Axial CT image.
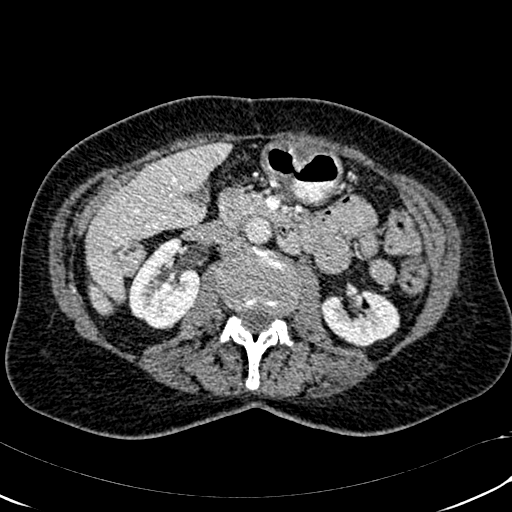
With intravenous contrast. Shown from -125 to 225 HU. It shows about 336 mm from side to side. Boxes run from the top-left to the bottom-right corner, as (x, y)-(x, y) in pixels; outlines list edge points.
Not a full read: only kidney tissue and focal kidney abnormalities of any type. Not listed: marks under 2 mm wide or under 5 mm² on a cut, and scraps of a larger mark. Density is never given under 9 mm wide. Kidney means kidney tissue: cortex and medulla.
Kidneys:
The right renal parenchyma is at (128, 237)-(202, 331), cut through its middle third. The left renal parenchyma is at (321, 288)-(401, 348); the slice crosses its middle third.
No focal abnormality is marked in either kidney on this image.